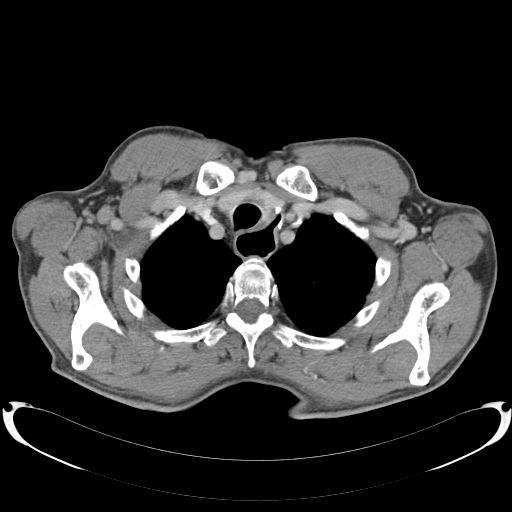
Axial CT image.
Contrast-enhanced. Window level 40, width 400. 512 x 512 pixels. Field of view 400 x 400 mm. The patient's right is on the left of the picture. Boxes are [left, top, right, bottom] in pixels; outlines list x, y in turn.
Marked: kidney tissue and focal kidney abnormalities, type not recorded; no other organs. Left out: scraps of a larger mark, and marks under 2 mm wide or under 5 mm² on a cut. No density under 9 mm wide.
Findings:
The slice lies above the level of the kidneys, by roughly 19 cm; no kidney tissue is cut.